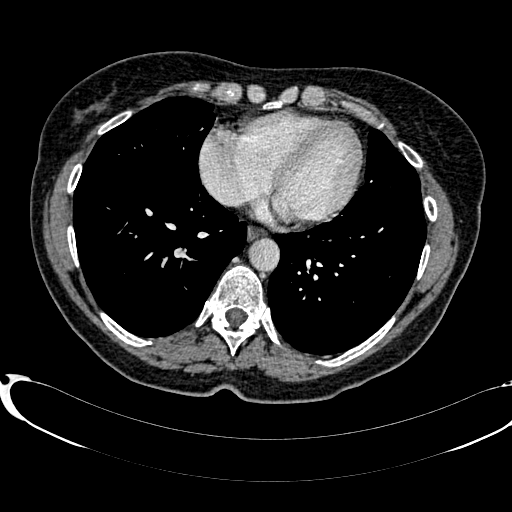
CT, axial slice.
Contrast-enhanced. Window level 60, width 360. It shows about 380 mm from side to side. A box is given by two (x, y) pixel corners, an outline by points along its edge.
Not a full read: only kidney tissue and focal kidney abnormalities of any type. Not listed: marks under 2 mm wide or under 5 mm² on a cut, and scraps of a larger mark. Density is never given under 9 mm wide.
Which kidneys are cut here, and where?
This slice is roughly 10 cm above the level of the kidneys and shows no kidney.
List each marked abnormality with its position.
None.